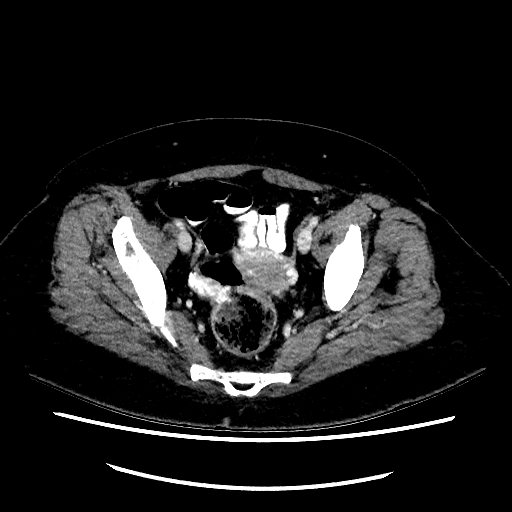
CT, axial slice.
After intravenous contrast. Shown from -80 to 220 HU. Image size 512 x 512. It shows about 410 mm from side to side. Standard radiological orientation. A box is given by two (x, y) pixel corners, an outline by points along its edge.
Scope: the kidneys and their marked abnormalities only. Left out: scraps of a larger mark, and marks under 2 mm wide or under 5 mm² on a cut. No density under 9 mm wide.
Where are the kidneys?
This slice is roughly 9 cm below the level of the kidneys and shows no kidney.
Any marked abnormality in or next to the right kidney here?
No.
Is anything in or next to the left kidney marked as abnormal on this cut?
No.